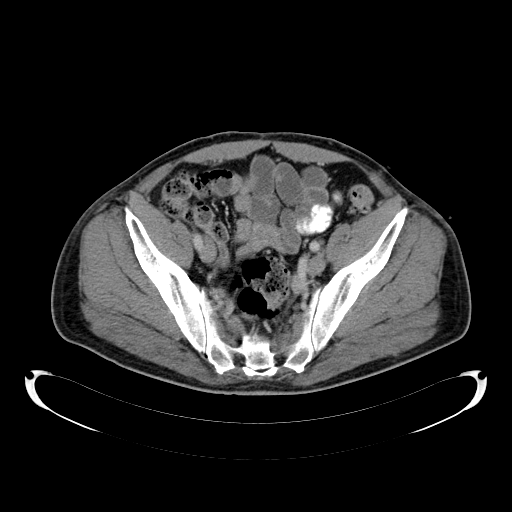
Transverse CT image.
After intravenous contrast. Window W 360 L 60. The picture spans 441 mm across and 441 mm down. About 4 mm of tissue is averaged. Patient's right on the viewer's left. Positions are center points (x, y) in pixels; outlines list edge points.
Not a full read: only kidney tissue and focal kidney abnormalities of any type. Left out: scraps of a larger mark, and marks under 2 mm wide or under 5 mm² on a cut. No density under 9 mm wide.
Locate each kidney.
This slice is roughly 9 cm below the level of the kidneys and shows no kidney.
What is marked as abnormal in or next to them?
None.